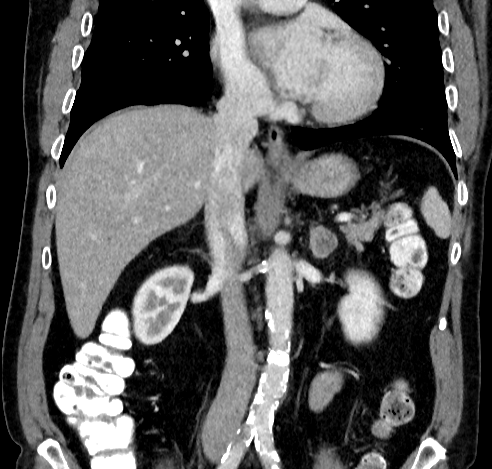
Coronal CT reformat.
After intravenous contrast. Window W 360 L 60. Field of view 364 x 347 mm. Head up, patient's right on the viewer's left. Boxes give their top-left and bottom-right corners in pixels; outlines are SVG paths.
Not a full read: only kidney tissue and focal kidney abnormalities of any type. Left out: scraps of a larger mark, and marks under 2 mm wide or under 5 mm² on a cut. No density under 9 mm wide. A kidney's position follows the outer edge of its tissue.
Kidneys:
The right renal parenchyma is at x1=131 y1=264 x2=195 y2=348. The left renal parenchyma is at x1=337 y1=271 x2=384 y2=345.
The left kidney shows no marked focal lesion here.